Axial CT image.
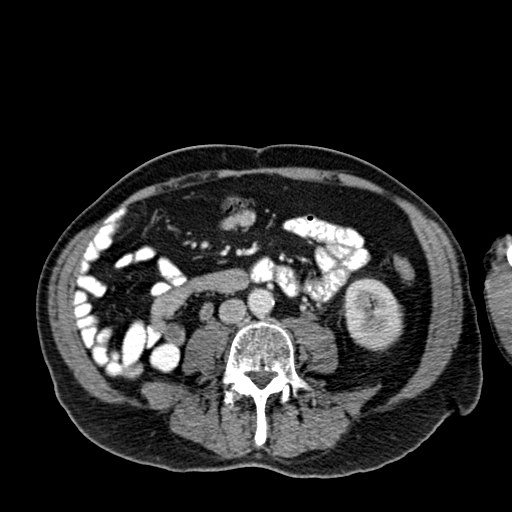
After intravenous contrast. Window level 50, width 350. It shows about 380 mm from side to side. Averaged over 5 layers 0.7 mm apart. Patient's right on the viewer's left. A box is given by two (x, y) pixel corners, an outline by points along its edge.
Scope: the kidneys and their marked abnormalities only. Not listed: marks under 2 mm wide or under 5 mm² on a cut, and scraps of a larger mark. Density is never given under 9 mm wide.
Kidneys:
No right kidney on this image. Left kidney tissue: outline (360, 279) (375, 279) (378, 282) (383, 283) (395, 296) (400, 308) (402, 309) (402, 334) (387, 349) (373, 350) (366, 348) (365, 346) (357, 344) (350, 335) (348, 323) (346, 322) (345, 317) (346, 288) (356, 280), at the level of its lower pole.
No focal abnormality is recorded in the left kidney on this cut.